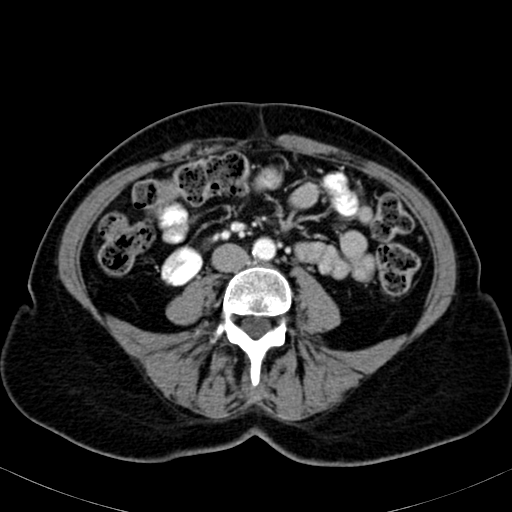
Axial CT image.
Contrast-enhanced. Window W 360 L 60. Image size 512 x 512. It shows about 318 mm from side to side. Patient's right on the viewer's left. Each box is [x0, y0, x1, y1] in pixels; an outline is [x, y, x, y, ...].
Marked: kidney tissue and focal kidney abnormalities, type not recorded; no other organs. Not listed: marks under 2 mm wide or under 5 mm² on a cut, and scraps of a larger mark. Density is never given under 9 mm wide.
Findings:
The slice lies below the level of the kidneys, by roughly 3 cm; no kidney tissue is cut.